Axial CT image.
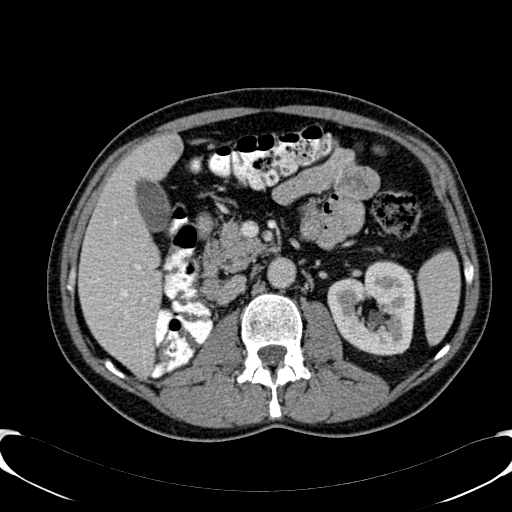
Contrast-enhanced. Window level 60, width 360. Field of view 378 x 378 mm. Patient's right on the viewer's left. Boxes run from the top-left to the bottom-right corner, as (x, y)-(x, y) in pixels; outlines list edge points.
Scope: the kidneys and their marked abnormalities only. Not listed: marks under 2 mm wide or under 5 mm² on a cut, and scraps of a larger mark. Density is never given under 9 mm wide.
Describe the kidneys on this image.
The right renal fossa holds no kidney. Left kidney tissue: outline (377, 261) (390, 261) (391, 263) (401, 265) (409, 272) (410, 277) (413, 280) (414, 318) (412, 340) (410, 341) (408, 349) (402, 354) (375, 355) (371, 354) (370, 352) (363, 351) (362, 349) (359, 349) (355, 347) (353, 344) (349, 343) (341, 335) (339, 327) (333, 320) (332, 311) (330, 310) (328, 304) (329, 289) (333, 284) (339, 282) (340, 280) (354, 279) (358, 280) (363, 286) (364, 282) (366, 281) (367, 268) (372, 263) (376, 263).
The left kidney shows no marked focal lesion here.